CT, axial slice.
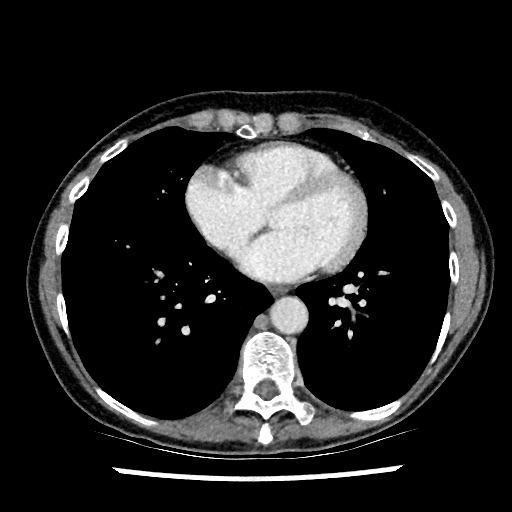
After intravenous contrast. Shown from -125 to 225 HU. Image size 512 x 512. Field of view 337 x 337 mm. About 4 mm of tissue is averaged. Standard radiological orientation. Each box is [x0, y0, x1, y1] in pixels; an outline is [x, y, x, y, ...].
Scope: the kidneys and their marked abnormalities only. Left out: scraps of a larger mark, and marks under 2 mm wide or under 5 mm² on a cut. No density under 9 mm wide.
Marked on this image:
No kidney is on this slice, which lies about 9 cm above the level of the kidneys.